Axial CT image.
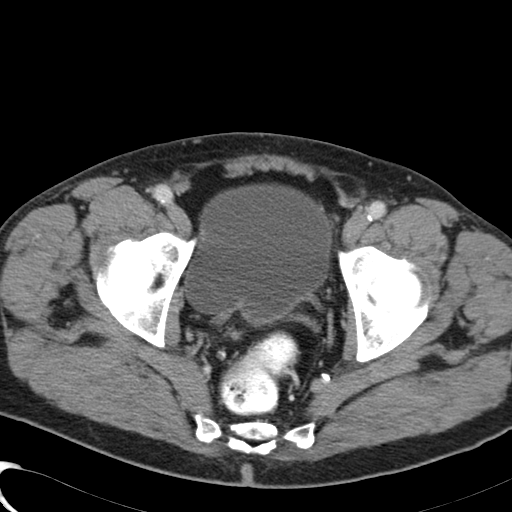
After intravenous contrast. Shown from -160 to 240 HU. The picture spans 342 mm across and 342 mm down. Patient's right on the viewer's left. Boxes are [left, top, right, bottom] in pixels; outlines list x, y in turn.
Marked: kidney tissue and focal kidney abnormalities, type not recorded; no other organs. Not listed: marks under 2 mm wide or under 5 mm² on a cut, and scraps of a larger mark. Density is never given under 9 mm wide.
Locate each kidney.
This slice is roughly 13 cm below the level of the kidneys and shows no kidney.
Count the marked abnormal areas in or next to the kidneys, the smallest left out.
None.